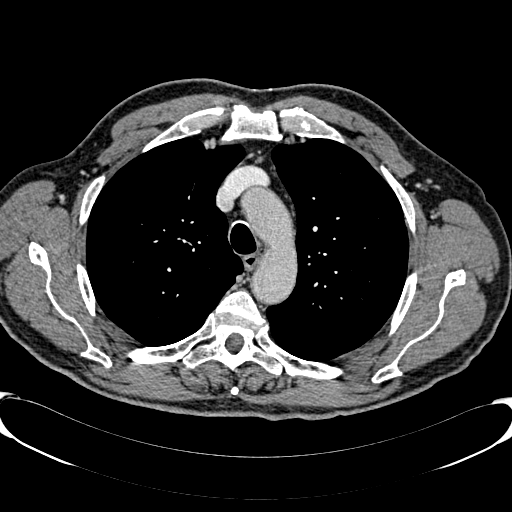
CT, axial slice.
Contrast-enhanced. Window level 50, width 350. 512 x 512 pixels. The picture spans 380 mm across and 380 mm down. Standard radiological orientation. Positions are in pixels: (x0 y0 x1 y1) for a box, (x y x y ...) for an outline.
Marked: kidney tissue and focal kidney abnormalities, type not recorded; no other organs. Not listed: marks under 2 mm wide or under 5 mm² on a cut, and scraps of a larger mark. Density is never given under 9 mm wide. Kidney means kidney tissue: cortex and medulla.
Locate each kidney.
No kidney is on this slice, which lies roughly 21 cm above the level of the kidneys.
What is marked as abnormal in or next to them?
None.